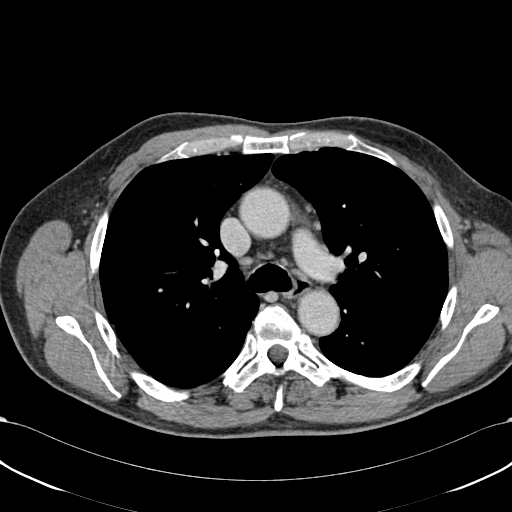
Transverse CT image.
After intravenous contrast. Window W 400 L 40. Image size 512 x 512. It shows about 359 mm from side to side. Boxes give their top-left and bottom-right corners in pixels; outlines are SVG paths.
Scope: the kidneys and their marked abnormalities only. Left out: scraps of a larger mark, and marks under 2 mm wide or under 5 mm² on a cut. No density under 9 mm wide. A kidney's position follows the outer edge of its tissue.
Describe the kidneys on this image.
This slice is roughly 19 cm above the level of the kidneys and shows no kidney.